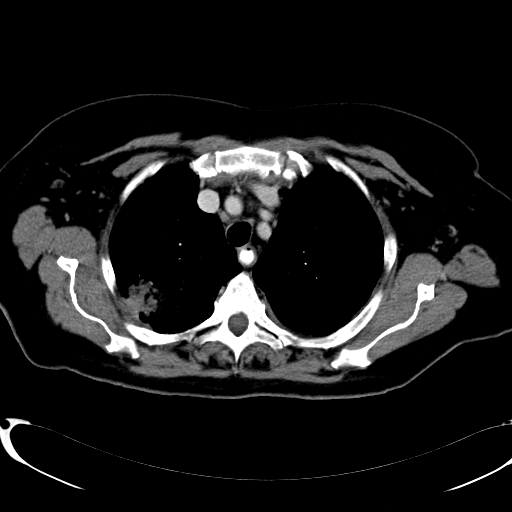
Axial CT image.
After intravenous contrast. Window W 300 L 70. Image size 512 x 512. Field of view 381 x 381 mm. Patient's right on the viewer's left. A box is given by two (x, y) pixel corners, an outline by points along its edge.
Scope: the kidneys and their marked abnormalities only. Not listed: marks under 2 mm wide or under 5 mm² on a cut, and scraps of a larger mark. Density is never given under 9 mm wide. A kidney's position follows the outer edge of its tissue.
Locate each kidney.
This slice is roughly 20 cm above the level of the kidneys and shows no kidney.
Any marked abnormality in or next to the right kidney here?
No.
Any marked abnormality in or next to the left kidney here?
No.